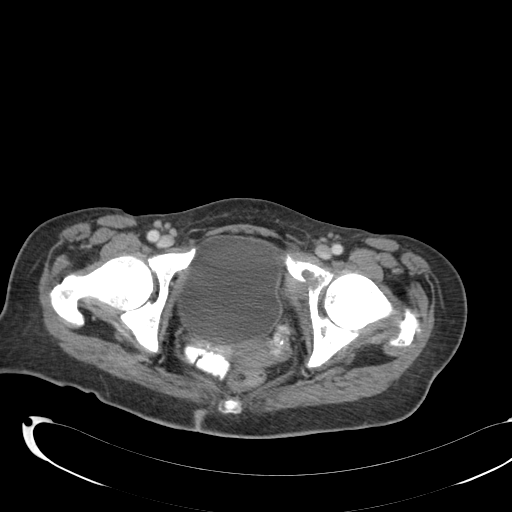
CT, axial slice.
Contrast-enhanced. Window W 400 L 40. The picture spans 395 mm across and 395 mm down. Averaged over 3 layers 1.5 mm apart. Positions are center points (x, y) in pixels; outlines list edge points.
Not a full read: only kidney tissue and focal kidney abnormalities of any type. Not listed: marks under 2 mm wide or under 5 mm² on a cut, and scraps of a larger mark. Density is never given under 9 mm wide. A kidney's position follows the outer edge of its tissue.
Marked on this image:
The slice lies below the level of the kidneys, by roughly 14 cm; no kidney tissue is cut.